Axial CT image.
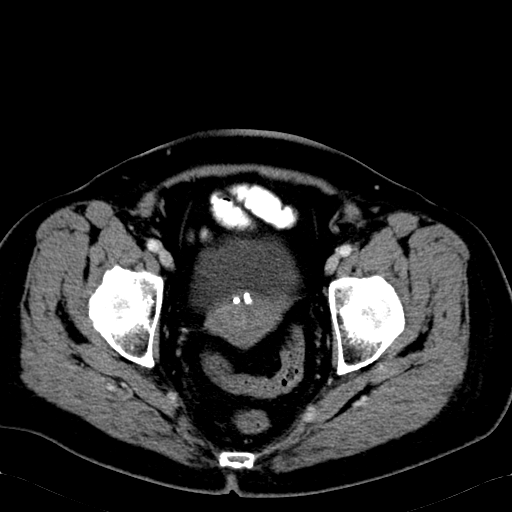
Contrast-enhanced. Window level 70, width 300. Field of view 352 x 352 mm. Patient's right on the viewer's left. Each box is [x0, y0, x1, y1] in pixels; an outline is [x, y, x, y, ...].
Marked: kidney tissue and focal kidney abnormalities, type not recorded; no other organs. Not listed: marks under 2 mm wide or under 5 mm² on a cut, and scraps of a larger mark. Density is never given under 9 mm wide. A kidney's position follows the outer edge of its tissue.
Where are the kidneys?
This slice is about 14 cm below the level of the kidney and shows no kidney.
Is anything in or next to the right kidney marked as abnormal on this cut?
No.
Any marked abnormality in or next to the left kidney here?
No.